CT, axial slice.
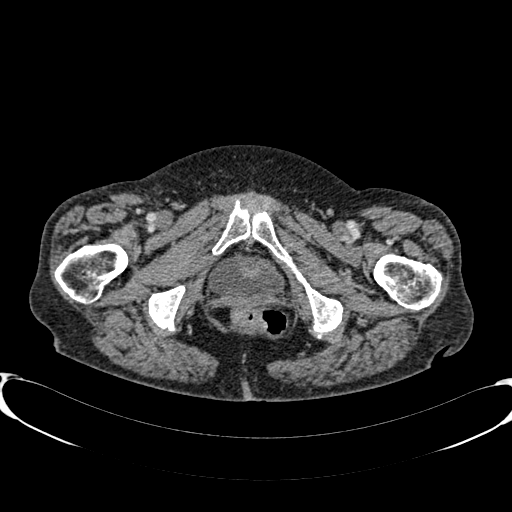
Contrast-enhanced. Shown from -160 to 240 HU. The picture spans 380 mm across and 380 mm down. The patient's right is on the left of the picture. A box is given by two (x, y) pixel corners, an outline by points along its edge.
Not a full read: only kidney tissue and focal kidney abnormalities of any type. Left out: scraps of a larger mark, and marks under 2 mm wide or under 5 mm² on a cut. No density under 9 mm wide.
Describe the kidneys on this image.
The slice lies below the level of the kidney, by about 17 cm; no kidney tissue is cut.